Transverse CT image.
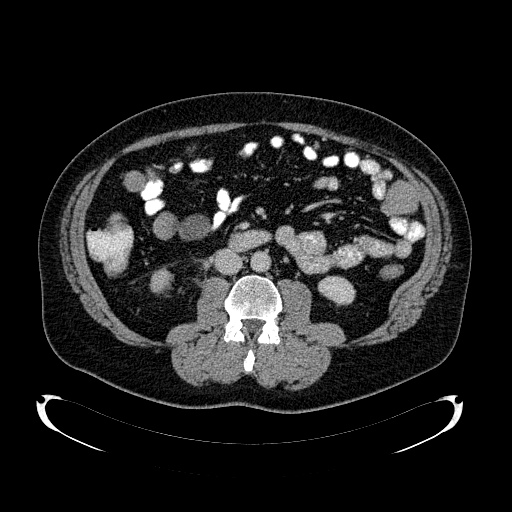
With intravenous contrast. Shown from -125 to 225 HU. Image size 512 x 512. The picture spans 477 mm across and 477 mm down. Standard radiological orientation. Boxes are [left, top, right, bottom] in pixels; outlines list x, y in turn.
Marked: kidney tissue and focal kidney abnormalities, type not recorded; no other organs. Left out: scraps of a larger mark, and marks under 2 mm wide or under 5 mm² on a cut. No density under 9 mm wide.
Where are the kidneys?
The right renal parenchyma is at [149, 266, 174, 294]; the slice crosses its lower third. Left kidney tissue: [317, 275, 356, 307], cut through its lower third.
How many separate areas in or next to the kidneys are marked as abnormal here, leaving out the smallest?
None to list on this cut.
No focal abnormality is marked in the left kidney on this image.